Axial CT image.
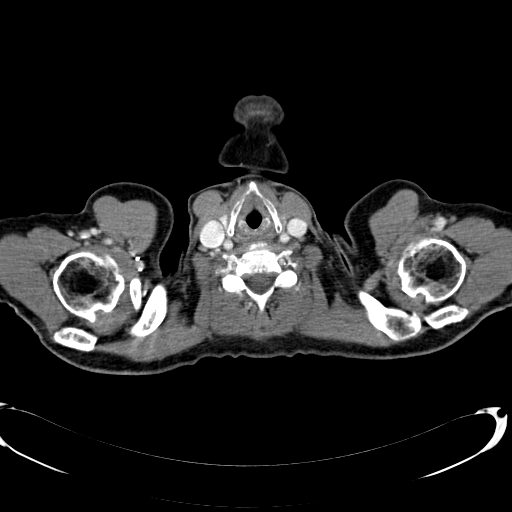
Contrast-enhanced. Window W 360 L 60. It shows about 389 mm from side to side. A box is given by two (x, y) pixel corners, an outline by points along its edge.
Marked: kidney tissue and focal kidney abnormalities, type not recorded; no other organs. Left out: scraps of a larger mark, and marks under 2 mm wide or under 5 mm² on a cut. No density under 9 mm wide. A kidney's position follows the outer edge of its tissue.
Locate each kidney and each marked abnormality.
No kidney is on this slice, which lies roughly 30 cm above the level of the kidney.